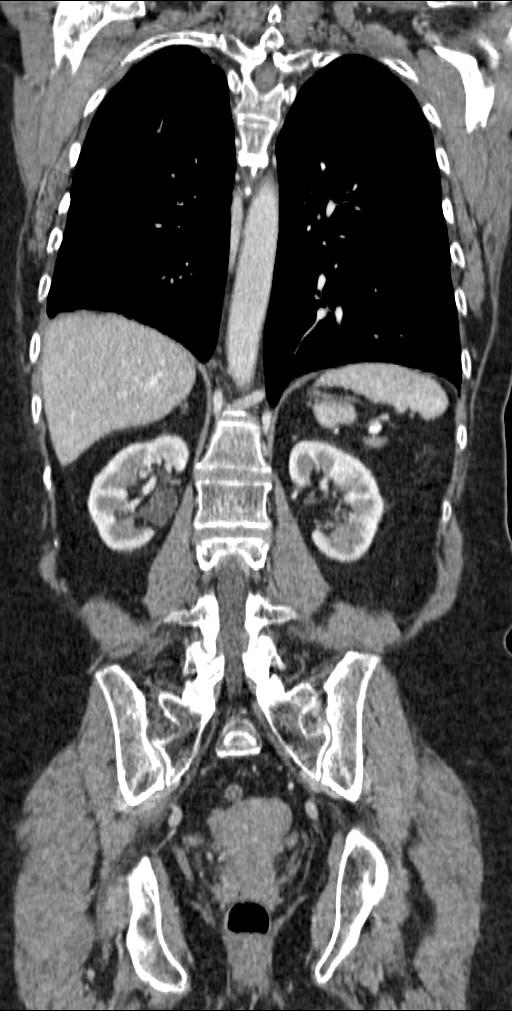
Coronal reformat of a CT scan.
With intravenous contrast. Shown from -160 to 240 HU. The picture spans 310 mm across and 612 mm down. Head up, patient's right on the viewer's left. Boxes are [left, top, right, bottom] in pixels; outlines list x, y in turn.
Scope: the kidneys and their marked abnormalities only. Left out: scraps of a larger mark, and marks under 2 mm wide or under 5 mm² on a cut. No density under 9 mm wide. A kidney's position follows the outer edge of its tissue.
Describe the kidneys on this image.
Right kidney [85, 434, 190, 552]. Left kidney [287, 439, 386, 564].
No focal lesion is recorded in either kidney on this cut.